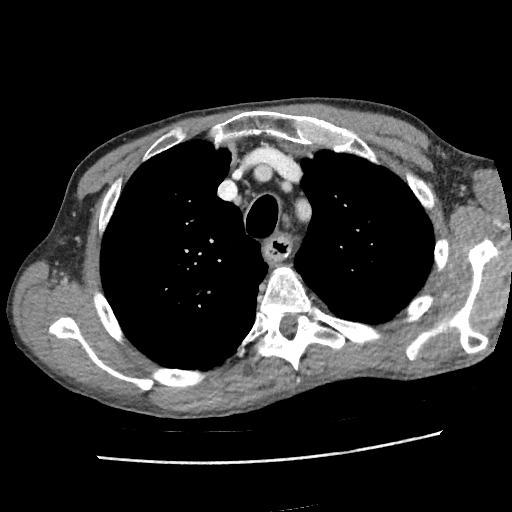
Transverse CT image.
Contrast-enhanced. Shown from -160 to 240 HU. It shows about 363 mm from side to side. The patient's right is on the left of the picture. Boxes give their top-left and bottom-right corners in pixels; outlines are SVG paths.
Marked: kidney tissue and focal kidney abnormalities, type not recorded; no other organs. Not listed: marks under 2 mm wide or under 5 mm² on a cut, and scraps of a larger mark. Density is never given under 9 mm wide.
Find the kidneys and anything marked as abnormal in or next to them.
The slice lies above the level of the kidneys, by roughly 17 cm; no kidney tissue is cut.